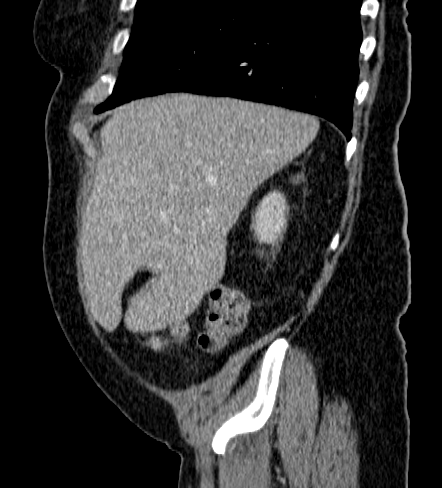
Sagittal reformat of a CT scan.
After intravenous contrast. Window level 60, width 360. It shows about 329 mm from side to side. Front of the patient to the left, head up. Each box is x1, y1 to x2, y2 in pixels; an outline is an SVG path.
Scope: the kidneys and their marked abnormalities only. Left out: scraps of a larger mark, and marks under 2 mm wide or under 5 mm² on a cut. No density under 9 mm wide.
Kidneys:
Right kidney tissue: outline M268 194H282L286 202V209L284 211L285 222L282 233L279 239L274 244H261L255 238V231L252 228L253 216L256 213V210L260 202Z.
- Right renal focal lesion, at x1=293 y1=174 x2=303 y2=180; seen only at its margin on this cut.